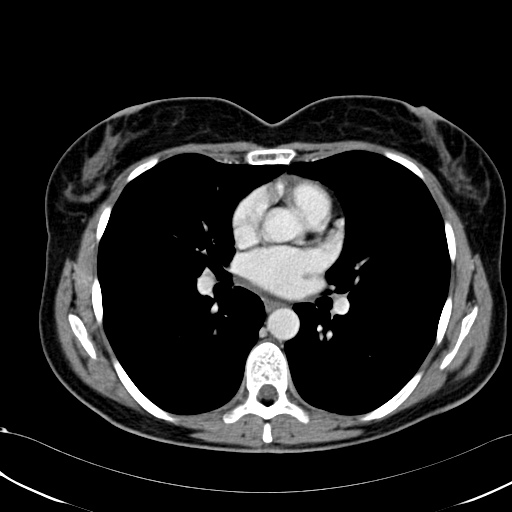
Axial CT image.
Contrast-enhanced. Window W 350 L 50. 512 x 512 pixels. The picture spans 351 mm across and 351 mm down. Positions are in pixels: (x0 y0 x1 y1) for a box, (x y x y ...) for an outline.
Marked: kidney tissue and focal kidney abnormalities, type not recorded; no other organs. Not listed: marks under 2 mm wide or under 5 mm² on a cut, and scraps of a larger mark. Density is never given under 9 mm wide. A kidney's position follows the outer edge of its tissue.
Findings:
This slice is about 11 cm above the level of the kidneys and shows no kidney.